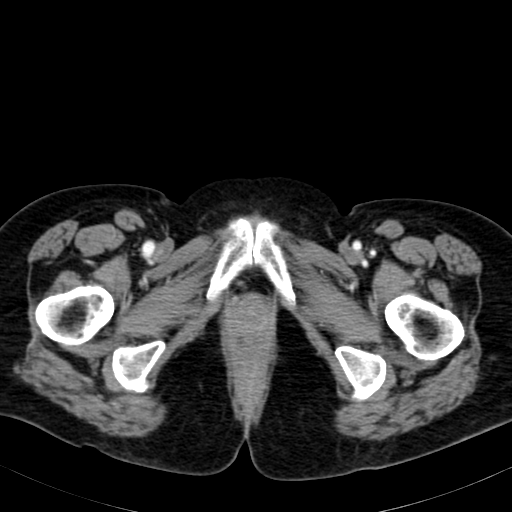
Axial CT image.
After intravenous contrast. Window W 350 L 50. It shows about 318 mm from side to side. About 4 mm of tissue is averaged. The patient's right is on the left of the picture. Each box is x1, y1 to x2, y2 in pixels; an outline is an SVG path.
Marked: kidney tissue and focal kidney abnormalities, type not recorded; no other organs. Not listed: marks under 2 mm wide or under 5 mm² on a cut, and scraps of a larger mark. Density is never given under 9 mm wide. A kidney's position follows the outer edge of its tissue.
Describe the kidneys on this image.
No kidney is on this slice, which lies about 22 cm below the level of the kidneys.